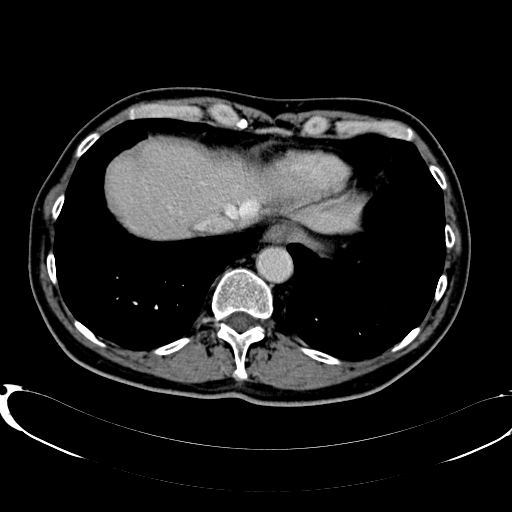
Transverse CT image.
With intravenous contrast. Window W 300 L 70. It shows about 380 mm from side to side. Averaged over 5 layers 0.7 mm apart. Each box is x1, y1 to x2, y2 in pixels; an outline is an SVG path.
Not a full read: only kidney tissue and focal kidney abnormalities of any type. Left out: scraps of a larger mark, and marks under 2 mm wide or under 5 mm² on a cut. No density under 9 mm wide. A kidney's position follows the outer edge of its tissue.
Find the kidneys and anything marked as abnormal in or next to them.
This slice is about 8 cm above the level of the kidney and shows no kidney.